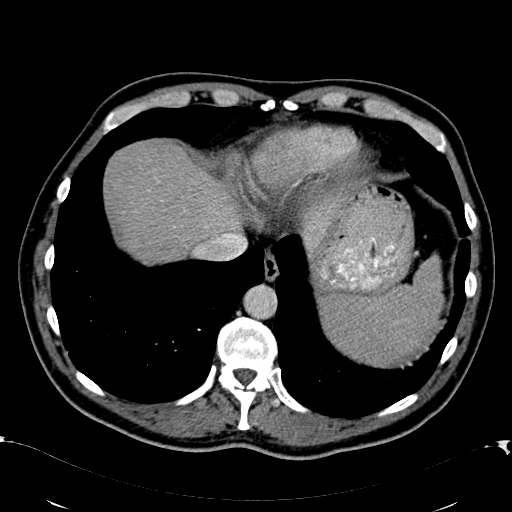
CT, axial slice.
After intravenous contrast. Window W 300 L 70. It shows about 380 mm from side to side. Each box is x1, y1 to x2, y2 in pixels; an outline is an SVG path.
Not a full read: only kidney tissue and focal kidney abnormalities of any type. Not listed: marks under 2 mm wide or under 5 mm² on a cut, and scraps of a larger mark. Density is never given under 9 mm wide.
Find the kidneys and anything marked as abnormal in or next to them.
No kidney is on this slice, which lies roughly 3 cm above the level of the kidneys.